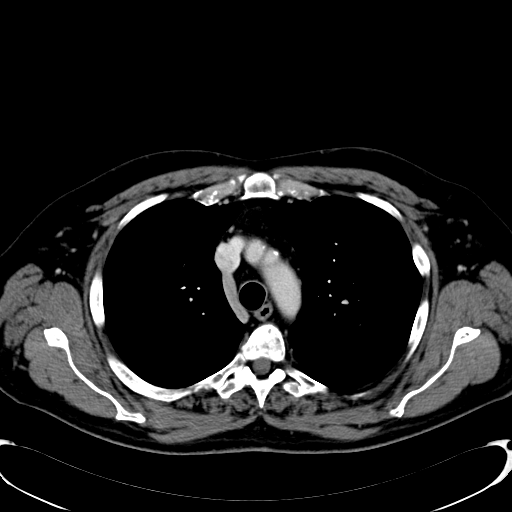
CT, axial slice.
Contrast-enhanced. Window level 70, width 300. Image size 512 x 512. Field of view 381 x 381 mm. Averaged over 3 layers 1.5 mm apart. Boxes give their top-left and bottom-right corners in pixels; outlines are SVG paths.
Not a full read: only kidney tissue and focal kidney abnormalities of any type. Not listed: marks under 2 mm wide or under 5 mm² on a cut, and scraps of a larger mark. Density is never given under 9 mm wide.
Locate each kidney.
No kidney is on this slice, which lies about 22 cm above the level of the kidneys.
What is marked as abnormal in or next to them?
None.